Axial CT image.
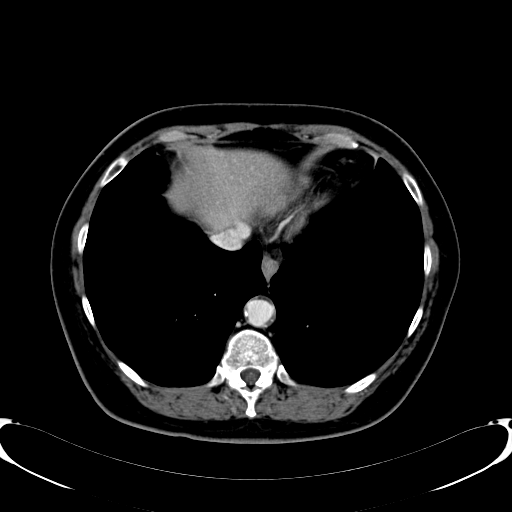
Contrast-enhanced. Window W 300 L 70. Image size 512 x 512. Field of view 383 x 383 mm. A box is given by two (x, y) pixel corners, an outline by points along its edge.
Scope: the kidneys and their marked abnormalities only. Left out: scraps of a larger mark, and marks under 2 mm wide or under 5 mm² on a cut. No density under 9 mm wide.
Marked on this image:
The slice lies above the level of the kidneys, by roughly 6 cm; no kidney tissue is cut.